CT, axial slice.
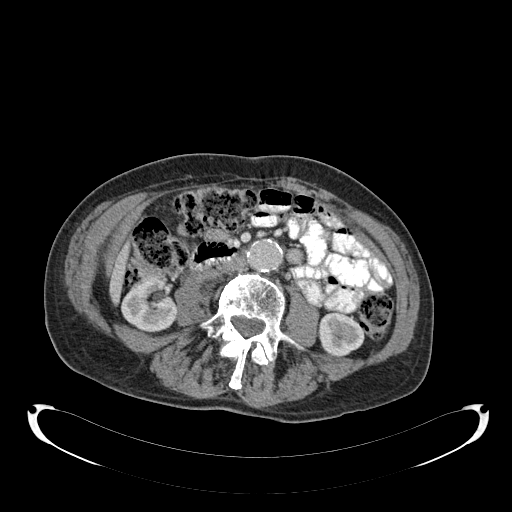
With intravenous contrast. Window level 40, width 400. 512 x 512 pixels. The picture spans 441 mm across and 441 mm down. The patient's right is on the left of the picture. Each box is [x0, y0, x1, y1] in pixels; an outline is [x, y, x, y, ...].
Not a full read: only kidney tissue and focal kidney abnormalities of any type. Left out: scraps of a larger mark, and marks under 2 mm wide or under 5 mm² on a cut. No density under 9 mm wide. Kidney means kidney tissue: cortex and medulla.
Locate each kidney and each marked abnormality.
Right kidney tissue: [120, 275, 179, 334]. Left kidney tissue: [317, 311, 367, 358], cut through its lower pole.